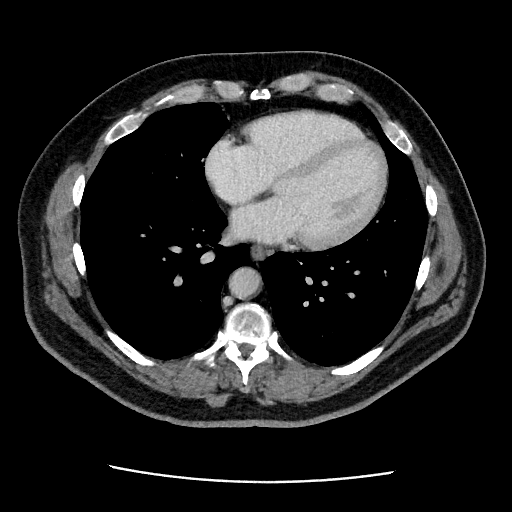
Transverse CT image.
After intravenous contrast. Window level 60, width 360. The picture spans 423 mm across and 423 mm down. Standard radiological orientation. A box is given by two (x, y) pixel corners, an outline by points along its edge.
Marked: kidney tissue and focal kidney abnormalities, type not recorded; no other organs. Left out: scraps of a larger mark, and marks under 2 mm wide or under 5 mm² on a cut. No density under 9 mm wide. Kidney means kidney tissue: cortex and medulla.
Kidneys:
This slice is about 9 cm above the level of the kidneys and shows no kidney.